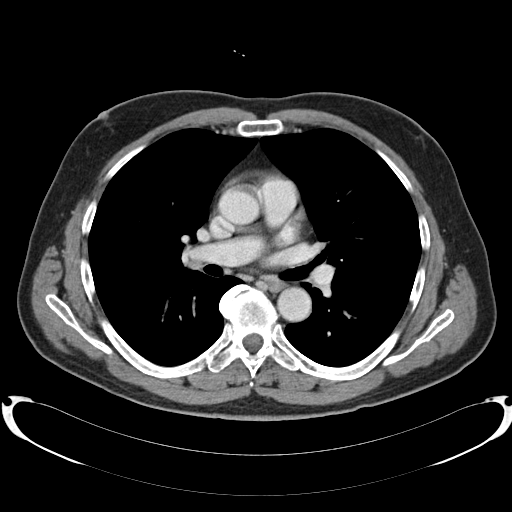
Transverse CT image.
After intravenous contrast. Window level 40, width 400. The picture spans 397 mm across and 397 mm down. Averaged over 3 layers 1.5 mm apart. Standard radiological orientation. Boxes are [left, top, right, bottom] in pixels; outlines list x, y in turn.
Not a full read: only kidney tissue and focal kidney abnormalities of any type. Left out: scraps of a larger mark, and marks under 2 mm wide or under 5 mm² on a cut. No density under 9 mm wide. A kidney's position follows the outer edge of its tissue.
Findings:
No kidney is on this slice, which lies roughly 16 cm above the level of the kidneys.